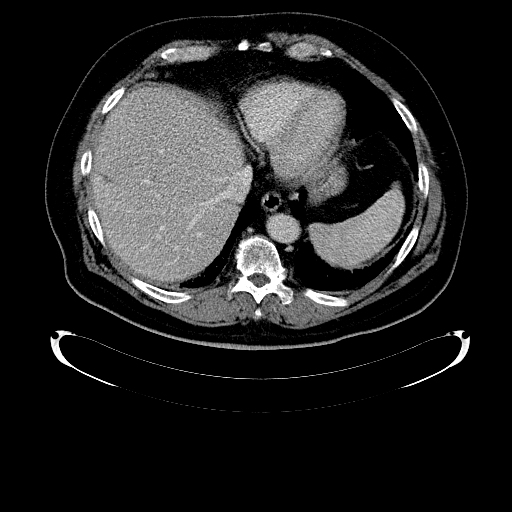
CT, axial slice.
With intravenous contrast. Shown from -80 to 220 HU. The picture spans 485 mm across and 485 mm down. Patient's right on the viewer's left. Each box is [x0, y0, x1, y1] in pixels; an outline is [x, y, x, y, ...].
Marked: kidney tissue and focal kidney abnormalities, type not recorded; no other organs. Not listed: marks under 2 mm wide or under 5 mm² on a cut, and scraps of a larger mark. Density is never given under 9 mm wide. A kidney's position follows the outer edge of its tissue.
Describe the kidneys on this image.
The slice lies above the level of the kidneys, by roughly 6 cm; no kidney tissue is cut.